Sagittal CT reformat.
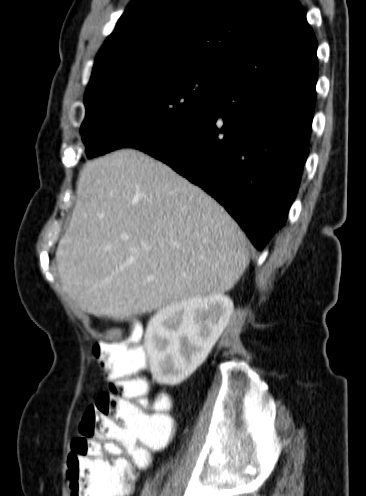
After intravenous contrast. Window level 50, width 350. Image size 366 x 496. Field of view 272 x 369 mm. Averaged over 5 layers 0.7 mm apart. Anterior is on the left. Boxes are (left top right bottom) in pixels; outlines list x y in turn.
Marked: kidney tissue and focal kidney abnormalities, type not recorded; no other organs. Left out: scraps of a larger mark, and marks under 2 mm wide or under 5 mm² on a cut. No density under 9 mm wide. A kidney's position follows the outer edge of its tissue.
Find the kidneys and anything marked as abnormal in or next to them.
Right kidney tissue: outline (211 295 227 296 233 301 234 310 233 314 227 322 205 361 185 381 181 383 170 385 156 381 149 363 148 354 145 349 145 337 148 332 146 330 160 310 167 308 178 301).
No lesion is recorded in the right kidney on this cut.